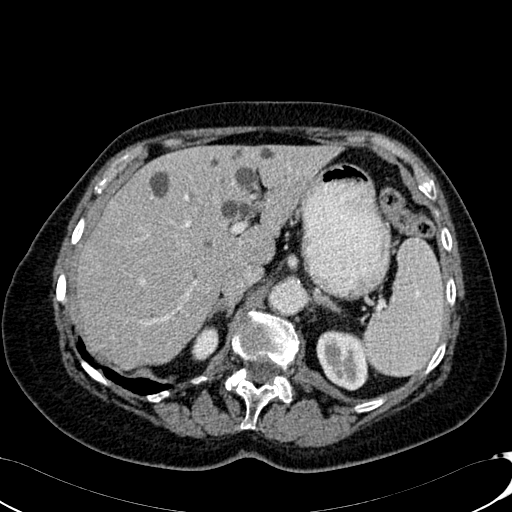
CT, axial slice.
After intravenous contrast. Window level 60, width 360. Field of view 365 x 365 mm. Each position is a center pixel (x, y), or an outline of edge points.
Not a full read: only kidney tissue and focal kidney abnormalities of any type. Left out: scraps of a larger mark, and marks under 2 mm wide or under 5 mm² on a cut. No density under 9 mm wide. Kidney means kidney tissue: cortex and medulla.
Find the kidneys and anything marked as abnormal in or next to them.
Right kidney tissue: outline (205, 330) (216, 330) (217, 334) (216, 349) (215, 351) (210, 354) (208, 358) (202, 359) (201, 361) (196, 361) (194, 356) (192, 355) (192, 348) (194, 347) (196, 339), cut through its upper pole. Left kidney tissue: outline (328, 331) (342, 332) (343, 334) (352, 335) (361, 342) (363, 346) (363, 351) (365, 352) (366, 362) (368, 363) (368, 377) (366, 378) (366, 382) (358, 389) (344, 389) (343, 387) (332, 383) (325, 376) (323, 367) (318, 361) (317, 344) (318, 339) (321, 335); the slice crosses its upper pole.
No focal abnormality is marked in either kidney on this image.